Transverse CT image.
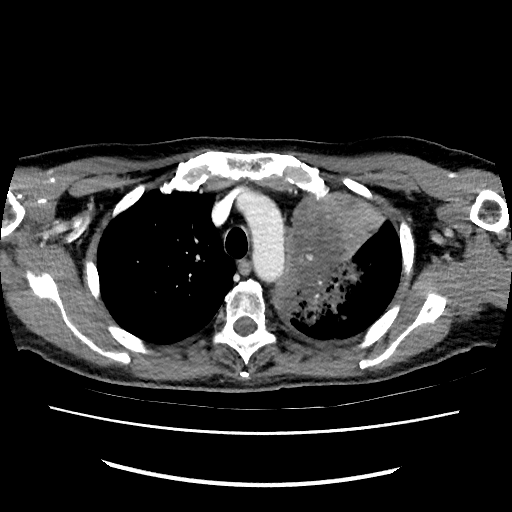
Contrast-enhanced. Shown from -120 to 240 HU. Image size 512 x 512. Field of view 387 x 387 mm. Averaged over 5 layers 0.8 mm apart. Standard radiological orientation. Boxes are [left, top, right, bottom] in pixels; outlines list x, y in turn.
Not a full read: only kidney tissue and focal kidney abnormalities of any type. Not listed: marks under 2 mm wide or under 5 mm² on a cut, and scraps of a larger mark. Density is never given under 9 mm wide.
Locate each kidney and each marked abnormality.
This slice is roughly 22 cm above the level of the kidney and shows no kidney.